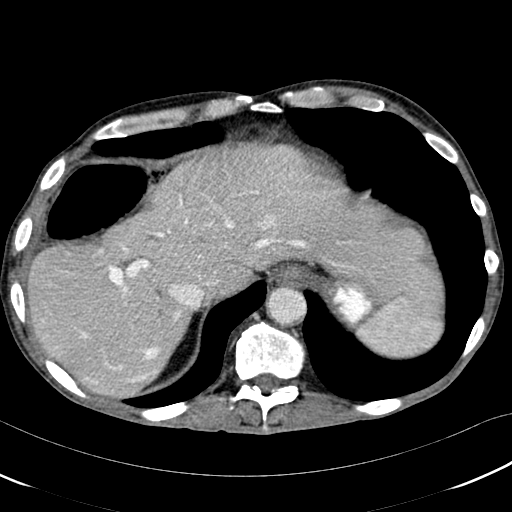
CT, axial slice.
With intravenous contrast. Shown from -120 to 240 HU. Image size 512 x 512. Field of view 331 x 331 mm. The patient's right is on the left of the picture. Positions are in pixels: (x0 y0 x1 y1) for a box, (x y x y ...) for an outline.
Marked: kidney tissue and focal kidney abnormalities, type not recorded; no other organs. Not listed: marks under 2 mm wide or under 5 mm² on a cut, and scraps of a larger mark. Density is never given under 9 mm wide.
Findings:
This slice is less than 3 cm above the level of the kidneys and shows no kidney.